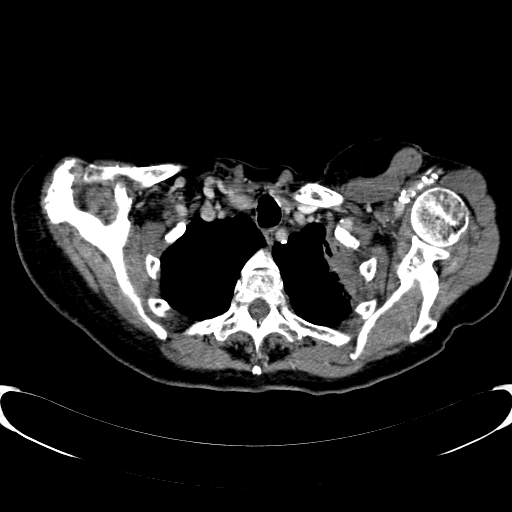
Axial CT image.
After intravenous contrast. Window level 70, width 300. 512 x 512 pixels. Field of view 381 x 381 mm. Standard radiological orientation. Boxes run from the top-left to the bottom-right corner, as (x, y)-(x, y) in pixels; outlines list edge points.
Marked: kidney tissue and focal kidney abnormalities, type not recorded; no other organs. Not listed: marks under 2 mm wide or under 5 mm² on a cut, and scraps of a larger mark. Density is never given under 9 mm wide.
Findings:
No kidney is on this slice, which lies about 18 cm above the level of the kidneys.